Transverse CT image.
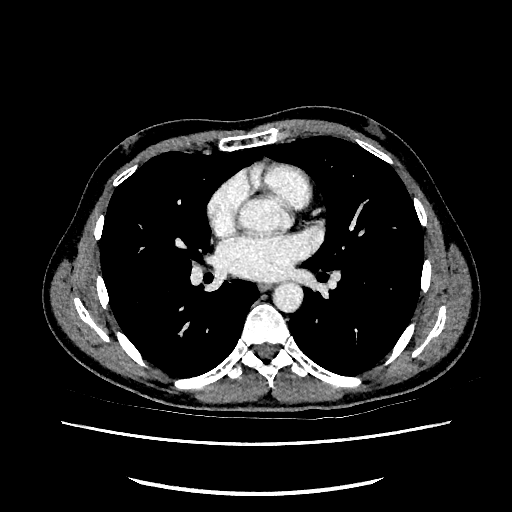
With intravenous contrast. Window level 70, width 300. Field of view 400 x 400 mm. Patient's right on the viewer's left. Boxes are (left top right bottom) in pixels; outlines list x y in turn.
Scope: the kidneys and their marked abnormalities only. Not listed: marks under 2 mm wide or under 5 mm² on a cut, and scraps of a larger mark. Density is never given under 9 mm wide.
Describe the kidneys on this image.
No kidney is on this slice, which lies roughly 14 cm above the level of the kidneys.